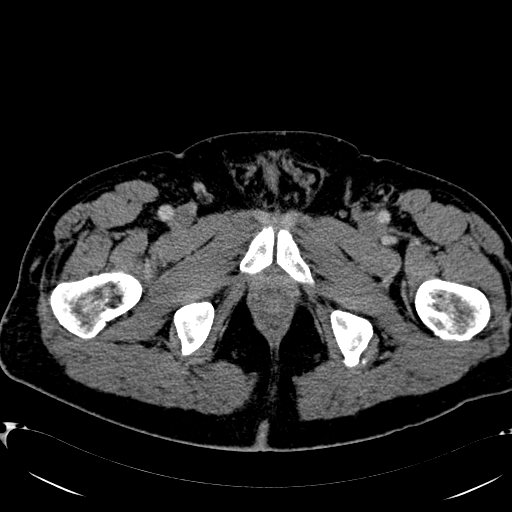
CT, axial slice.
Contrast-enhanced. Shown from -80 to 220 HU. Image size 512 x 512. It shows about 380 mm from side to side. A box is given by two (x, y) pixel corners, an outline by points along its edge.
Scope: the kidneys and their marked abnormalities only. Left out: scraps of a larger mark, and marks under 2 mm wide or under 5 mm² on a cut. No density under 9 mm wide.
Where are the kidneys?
The slice lies below the level of the kidney, by about 22 cm; no kidney tissue is cut.
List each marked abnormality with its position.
None.